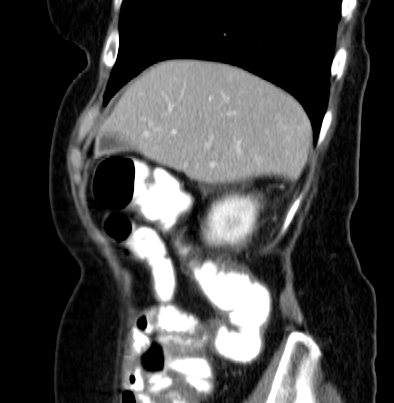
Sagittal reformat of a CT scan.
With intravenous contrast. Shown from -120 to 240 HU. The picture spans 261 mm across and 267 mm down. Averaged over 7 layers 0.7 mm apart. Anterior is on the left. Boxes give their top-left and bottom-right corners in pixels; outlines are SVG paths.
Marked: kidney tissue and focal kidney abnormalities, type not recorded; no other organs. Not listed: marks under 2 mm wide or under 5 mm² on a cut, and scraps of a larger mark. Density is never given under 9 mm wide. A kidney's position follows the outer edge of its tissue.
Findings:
Right kidney tissue: x1=203 y1=195 x2=260 y2=245.
The right kidney shows no marked lesion here.